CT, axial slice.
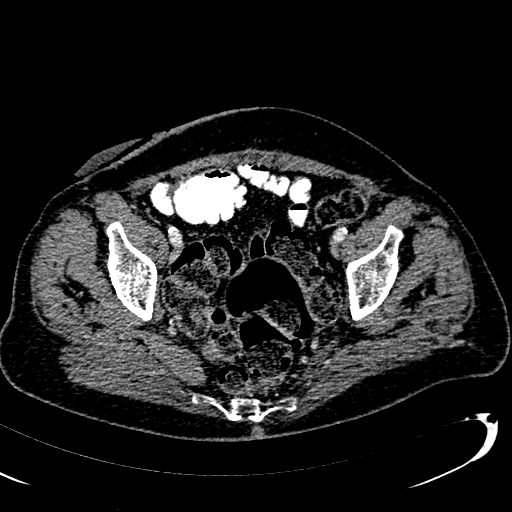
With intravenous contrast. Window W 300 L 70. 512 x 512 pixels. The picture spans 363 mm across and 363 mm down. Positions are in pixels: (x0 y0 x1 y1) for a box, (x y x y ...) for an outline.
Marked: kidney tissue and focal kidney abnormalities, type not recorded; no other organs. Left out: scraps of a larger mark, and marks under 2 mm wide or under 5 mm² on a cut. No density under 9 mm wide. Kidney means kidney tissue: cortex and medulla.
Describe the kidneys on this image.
The slice lies below the level of the kidneys, by roughly 10 cm; no kidney tissue is cut.